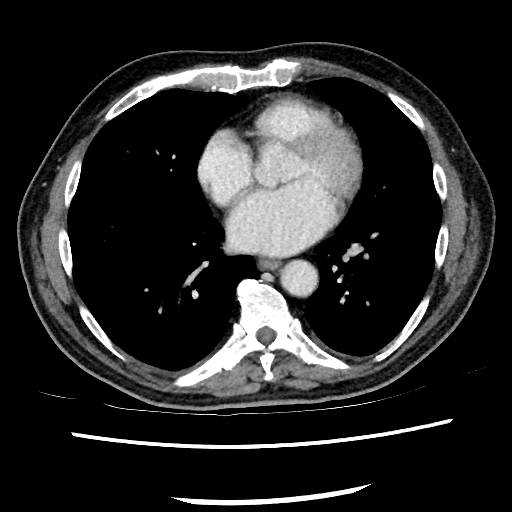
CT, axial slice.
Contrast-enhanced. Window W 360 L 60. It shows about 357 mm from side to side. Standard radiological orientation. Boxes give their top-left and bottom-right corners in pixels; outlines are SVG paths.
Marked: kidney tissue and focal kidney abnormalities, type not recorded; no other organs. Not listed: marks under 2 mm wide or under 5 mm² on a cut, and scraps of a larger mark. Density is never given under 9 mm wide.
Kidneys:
No kidney is on this slice, which lies about 9 cm above the level of the kidneys.